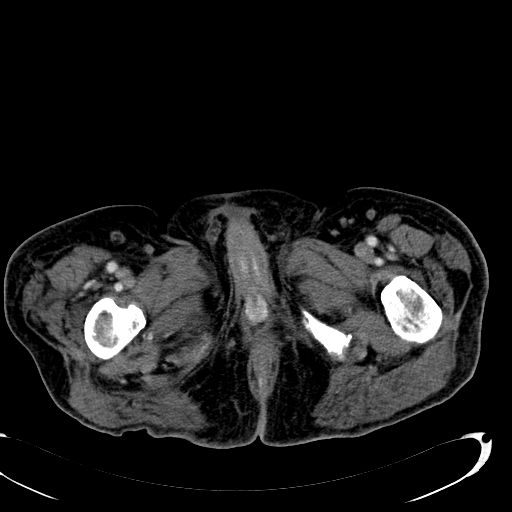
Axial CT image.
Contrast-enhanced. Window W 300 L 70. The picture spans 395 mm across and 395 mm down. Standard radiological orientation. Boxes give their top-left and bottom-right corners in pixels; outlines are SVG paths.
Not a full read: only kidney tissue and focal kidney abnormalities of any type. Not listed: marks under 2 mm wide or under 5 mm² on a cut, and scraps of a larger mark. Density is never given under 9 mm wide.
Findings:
This slice is roughly 19 cm below the level of the kidneys and shows no kidney.